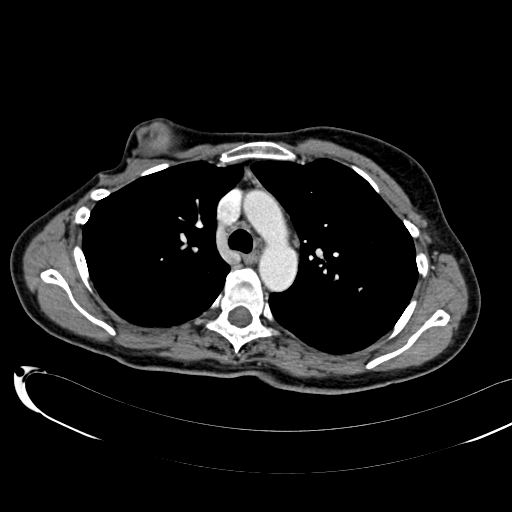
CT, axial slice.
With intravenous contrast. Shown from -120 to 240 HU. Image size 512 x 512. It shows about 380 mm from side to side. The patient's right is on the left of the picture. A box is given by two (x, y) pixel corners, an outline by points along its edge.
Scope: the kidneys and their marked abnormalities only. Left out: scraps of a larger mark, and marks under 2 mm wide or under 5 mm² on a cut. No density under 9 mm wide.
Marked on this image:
No kidney is on this slice, which lies roughly 16 cm above the level of the kidneys.